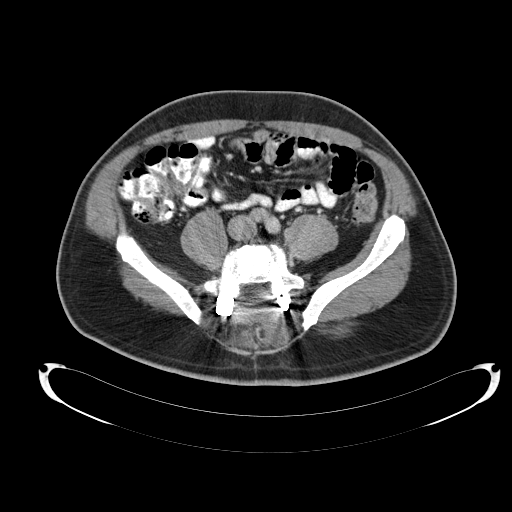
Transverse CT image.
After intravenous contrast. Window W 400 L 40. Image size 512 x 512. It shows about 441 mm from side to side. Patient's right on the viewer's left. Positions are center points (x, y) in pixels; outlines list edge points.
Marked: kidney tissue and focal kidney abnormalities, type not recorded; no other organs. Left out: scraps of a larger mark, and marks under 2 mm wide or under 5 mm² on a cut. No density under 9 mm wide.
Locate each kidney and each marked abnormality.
This slice is about 5 cm below the level of the kidneys and shows no kidney.